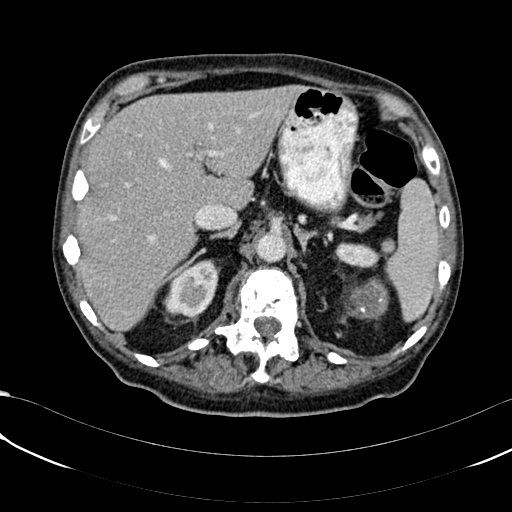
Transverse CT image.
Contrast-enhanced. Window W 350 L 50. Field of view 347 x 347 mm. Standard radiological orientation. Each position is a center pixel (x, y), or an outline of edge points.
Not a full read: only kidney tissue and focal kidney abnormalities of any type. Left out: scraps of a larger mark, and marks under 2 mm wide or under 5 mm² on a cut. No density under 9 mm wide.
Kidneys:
Right kidney tissue: outline (205, 261) (210, 261) (214, 266) (215, 270) (217, 271) (217, 285) (215, 286) (214, 297) (212, 298) (210, 304) (205, 310) (203, 310) (201, 313) (193, 317) (187, 316) (186, 314) (179, 313) (178, 311) (177, 311) (176, 313) (171, 313) (167, 308) (167, 298) (170, 294) (173, 280) (179, 275) (181, 271) (189, 269) (190, 267) (194, 267) (196, 264) (204, 263), cut through its upper third. Left kidney tissue: outline (342, 244) (355, 244) (359, 246) (367, 247) (373, 250) (377, 254) (377, 259) (374, 264) (369, 267) (362, 265) (348, 264) (346, 262) (341, 261) (337, 256) (337, 249).
- The left kidney has a focal abnormality of 30 by 25 mm, at center (367, 300); mean about 50 HU.
No focal abnormality is marked in the right kidney on this image.